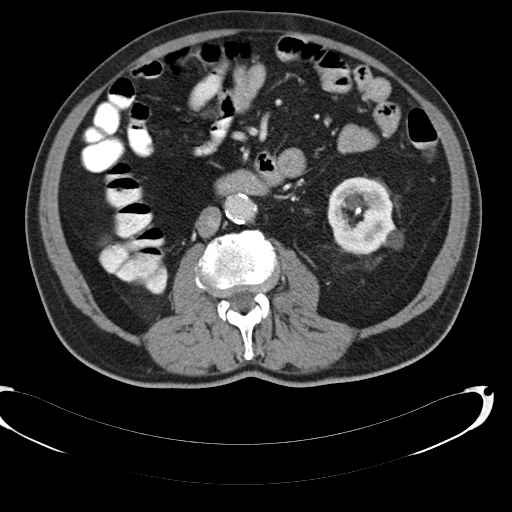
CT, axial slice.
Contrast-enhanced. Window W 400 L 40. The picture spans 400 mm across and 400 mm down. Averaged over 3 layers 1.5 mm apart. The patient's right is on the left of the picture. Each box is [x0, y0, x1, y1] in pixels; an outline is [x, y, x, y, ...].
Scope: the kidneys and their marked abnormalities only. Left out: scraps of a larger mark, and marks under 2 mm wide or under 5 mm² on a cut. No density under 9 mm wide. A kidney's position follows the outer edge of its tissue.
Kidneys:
The right renal fossa holds no kidney. Left kidney tissue: outline [358, 177, 374, 180, 386, 189, 392, 202, 392, 222, 394, 224, 395, 223, 396, 230, 390, 232, 387, 235, 386, 244, 370, 253, 353, 253, 339, 245, 335, 238, 333, 227, 328, 220, 329, 196, 345, 180].
The left kidney has a lesion of 15 x 14 mm, posterolateral part, at [385, 230, 405, 250]; average density -5 HU, near water density.